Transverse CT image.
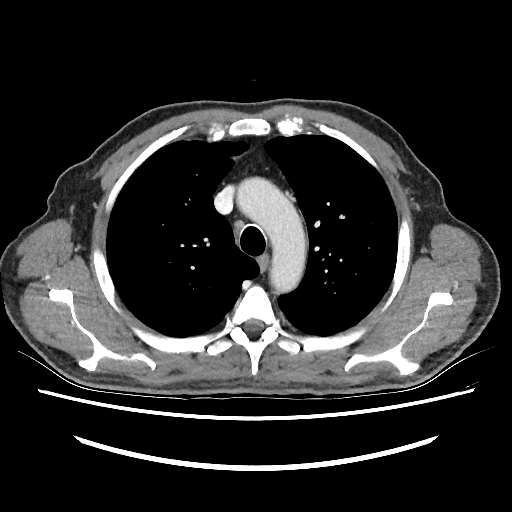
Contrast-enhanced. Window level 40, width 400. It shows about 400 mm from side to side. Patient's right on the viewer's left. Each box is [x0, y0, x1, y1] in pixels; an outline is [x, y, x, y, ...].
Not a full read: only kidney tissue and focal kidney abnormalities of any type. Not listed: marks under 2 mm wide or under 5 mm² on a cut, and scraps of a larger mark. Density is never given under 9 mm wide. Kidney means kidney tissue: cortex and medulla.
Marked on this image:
This slice is about 17 cm above the level of the kidneys and shows no kidney.